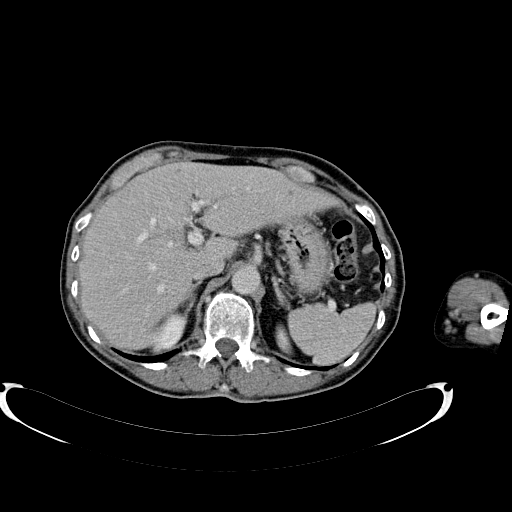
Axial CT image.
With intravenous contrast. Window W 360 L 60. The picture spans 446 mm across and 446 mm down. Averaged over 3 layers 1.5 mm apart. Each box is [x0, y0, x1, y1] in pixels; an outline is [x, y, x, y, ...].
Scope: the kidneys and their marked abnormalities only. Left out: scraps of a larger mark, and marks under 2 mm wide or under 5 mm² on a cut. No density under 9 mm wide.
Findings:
Right kidney tissue: outline [174, 314, 180, 314, 187, 318, 187, 323, 181, 337, 176, 346, 173, 348, 165, 349, 161, 352, 154, 352, 153, 342, 155, 335, 164, 324, 167, 318]; the slice crosses its upper pole. Left kidney tissue: outline [281, 325, 286, 330, 288, 334, 289, 342, 291, 347, 291, 351, 288, 353, 280, 350, 276, 343, 275, 333, 277, 327], cut through its upper pole.
No focal abnormality is recorded in either kidney on this cut.